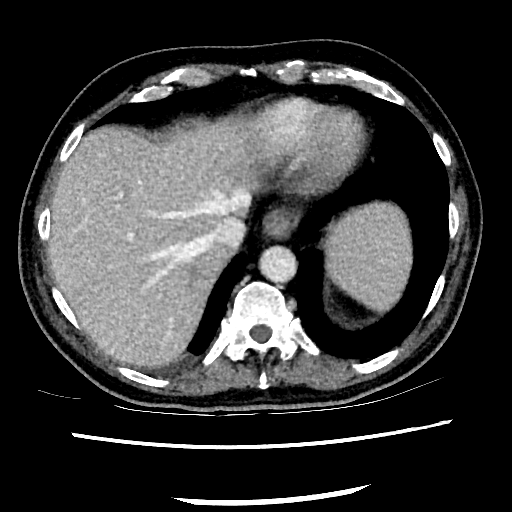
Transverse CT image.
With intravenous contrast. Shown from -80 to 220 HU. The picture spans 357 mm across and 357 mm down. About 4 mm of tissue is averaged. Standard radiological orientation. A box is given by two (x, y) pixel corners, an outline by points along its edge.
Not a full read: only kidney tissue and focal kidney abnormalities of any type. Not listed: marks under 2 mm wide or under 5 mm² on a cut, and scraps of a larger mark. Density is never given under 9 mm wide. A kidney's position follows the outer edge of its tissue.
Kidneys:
No kidney is on this slice, which lies about 4 cm above the level of the kidneys.